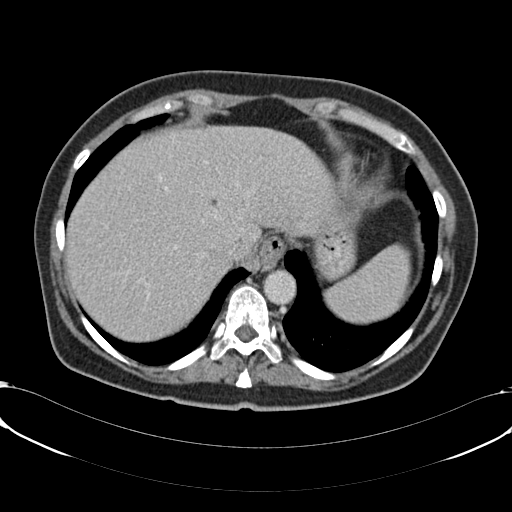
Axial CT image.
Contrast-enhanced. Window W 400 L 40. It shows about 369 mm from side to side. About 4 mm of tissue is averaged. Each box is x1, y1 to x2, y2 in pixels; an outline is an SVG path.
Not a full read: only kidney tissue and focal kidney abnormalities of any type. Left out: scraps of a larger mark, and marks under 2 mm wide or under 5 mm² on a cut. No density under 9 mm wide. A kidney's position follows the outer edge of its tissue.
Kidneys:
This slice is roughly 4 cm above the level of the kidneys and shows no kidney.